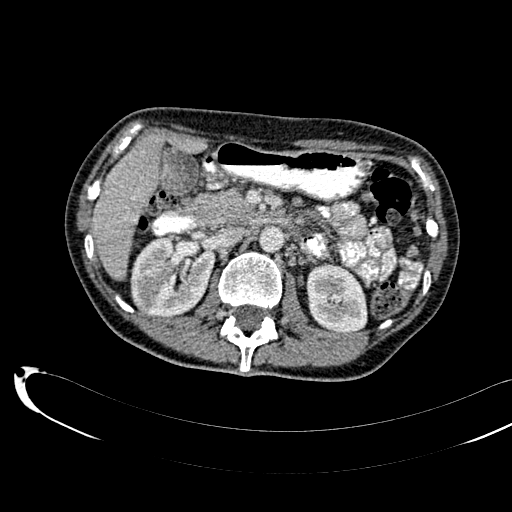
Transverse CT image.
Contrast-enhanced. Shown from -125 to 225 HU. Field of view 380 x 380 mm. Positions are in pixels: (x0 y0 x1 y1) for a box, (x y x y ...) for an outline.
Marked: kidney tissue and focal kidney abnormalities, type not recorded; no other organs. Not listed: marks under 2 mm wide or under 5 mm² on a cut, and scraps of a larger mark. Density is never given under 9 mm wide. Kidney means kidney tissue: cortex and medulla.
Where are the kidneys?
Right kidney (130 236 216 317), at the level of its middle third. Left kidney (305 263 370 335), at the level of its lower third.
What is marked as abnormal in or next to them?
- 2.1 x 1.1 cm focal lesion of the right kidney, lateral part, at (135 275 165 291); average density 70 HU, hypodense to the adjacent parenchyma (115 HU).
No focal lesion is recorded in the left kidney on this cut.